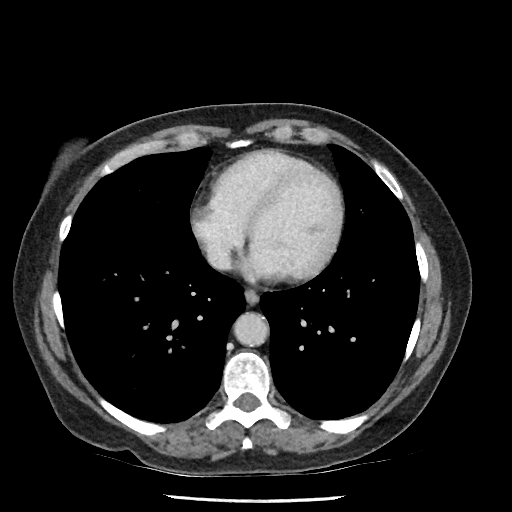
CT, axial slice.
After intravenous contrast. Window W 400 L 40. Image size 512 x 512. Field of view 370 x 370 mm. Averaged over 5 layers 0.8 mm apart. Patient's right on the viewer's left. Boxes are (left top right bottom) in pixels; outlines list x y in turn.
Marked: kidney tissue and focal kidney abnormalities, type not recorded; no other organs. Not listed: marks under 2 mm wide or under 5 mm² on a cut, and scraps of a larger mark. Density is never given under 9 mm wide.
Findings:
This slice is roughly 9 cm above the level of the kidneys and shows no kidney.